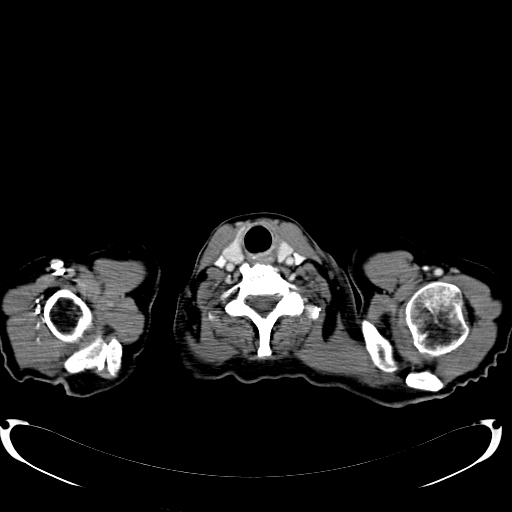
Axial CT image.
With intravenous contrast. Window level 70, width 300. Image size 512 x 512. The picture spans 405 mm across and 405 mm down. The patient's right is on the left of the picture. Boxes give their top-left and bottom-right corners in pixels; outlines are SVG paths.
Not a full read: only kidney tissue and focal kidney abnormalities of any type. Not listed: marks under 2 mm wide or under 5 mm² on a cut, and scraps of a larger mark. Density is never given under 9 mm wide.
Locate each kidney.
No kidney is on this slice, which lies roughly 31 cm above the level of the kidney.
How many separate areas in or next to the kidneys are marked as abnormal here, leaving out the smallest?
None.